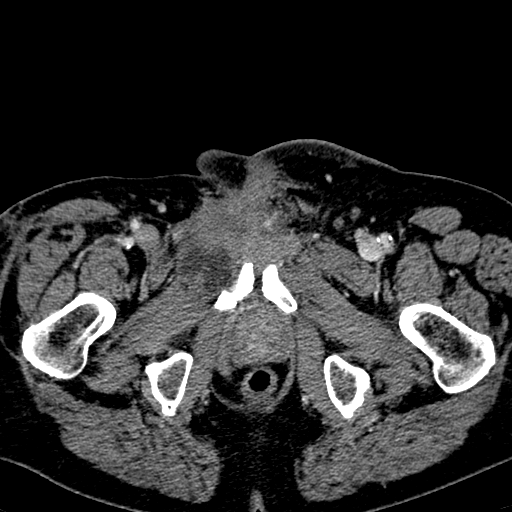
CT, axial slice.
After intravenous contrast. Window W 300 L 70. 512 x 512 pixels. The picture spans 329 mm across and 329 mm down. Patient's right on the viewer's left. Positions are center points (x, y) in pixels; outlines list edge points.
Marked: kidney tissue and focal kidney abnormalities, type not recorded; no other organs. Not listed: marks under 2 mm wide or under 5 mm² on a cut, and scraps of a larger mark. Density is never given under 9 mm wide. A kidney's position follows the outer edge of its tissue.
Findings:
No kidney is on this slice, which lies roughly 18 cm below the level of the kidneys.